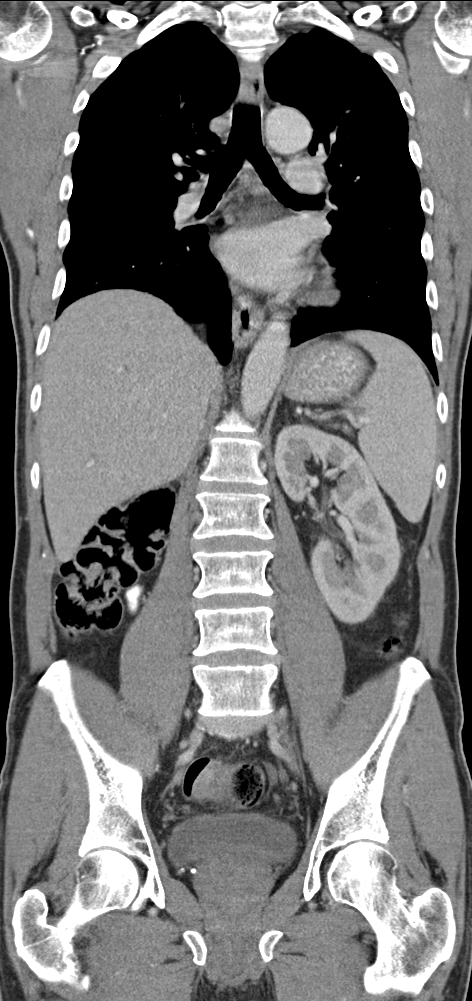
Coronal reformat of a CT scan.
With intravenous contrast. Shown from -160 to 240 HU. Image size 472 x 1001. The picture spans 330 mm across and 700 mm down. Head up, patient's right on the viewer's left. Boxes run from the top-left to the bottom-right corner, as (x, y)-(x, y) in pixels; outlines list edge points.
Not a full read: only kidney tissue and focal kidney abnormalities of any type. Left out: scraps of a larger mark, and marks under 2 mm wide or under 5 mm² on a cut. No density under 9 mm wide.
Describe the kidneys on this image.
The right renal fossa holds no kidney. Left kidney (273, 422)-(403, 626).
No focal lesion is recorded in the left kidney on this cut.